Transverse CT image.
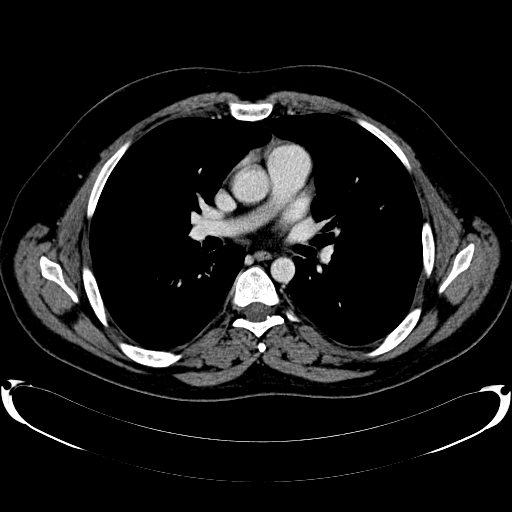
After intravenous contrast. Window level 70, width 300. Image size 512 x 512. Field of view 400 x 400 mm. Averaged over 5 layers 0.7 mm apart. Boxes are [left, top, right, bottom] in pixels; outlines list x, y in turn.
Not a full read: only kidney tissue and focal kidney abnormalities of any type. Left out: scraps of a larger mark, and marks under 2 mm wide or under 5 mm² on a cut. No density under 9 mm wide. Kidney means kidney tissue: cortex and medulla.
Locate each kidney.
No kidney is on this slice, which lies roughly 16 cm above the level of the kidneys.
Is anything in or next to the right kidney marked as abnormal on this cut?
No.
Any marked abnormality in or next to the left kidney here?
No.